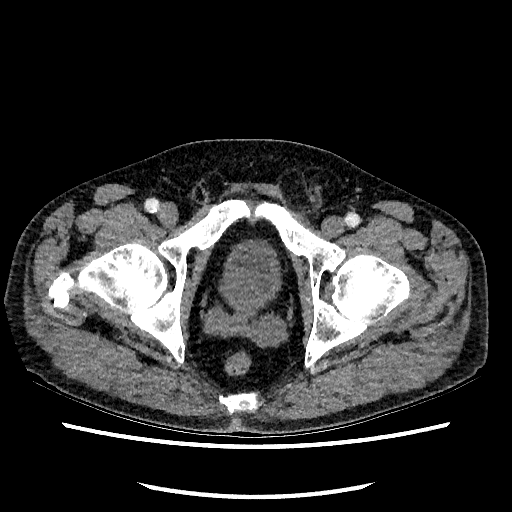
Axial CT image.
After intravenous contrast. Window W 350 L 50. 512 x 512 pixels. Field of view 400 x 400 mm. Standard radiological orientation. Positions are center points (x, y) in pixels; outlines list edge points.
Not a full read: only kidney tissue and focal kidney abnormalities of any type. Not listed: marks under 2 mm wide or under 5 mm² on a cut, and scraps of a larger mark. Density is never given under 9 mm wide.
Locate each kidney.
This slice is roughly 18 cm below the level of the kidneys and shows no kidney.
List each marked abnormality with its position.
None.